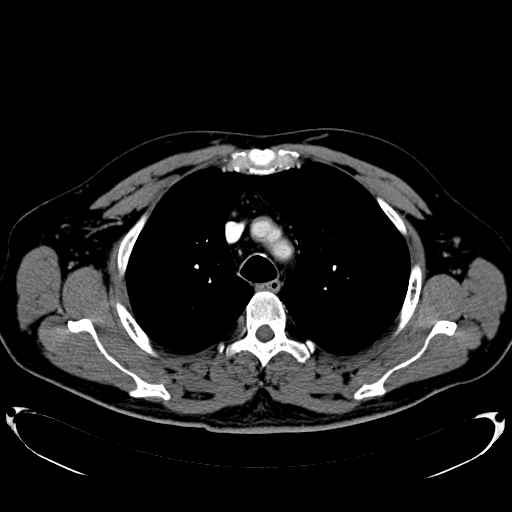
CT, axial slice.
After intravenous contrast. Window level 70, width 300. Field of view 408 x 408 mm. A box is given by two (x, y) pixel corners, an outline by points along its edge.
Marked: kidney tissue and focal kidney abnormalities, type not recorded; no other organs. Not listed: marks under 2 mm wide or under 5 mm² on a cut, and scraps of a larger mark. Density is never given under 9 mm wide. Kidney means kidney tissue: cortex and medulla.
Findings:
The slice lies above the level of the kidneys, by about 24 cm; no kidney tissue is cut.